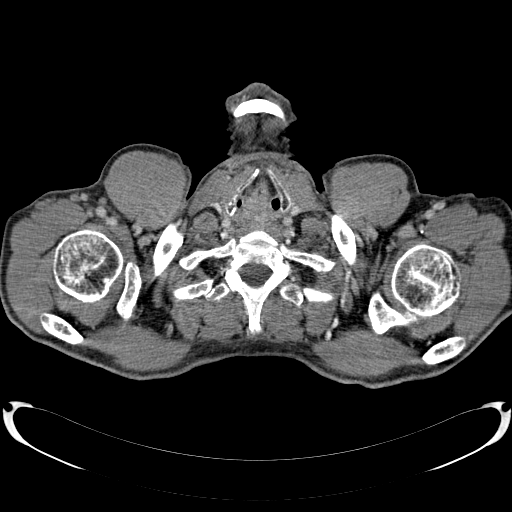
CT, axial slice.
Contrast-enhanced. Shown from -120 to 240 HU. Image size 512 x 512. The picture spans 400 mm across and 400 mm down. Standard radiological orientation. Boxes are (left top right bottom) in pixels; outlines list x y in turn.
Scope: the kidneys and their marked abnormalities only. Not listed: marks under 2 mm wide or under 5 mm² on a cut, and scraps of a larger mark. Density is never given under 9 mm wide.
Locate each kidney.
This slice is roughly 23 cm above the level of the kidneys and shows no kidney.
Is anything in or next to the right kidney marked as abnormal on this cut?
No.
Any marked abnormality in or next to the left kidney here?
No.